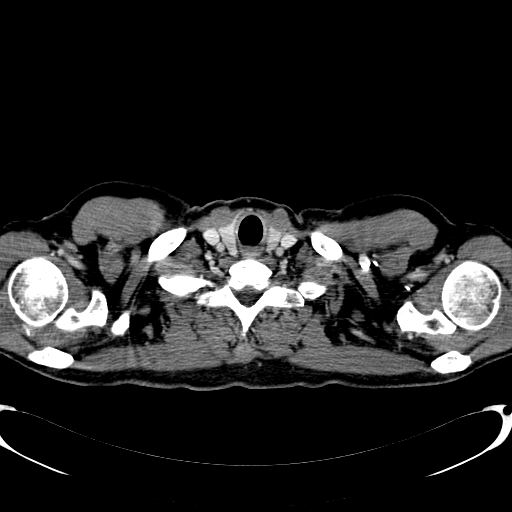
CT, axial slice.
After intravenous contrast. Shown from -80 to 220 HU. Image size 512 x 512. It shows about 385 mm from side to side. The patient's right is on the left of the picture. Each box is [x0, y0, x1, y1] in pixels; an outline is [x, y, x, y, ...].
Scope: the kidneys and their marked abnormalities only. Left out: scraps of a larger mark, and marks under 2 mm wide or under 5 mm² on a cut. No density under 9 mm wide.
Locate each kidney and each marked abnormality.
The slice lies above the level of the kidneys, by roughly 32 cm; no kidney tissue is cut.